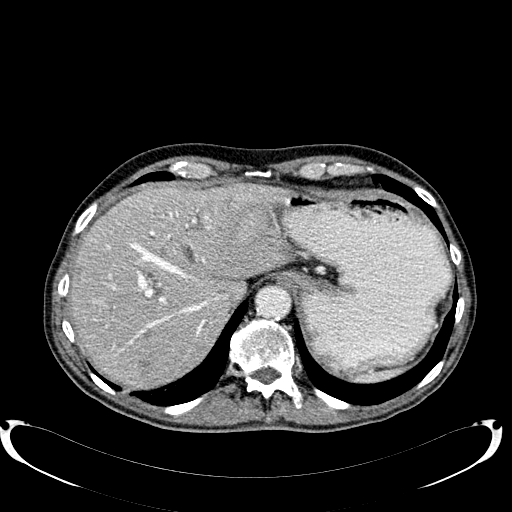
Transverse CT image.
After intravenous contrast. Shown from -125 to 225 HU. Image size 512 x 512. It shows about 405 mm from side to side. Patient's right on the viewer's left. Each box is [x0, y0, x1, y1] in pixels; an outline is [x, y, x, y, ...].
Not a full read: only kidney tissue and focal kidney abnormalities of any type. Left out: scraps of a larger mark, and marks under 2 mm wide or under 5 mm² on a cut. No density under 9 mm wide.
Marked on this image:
The slice lies above the level of the kidney, by roughly 5 cm; no kidney tissue is cut.